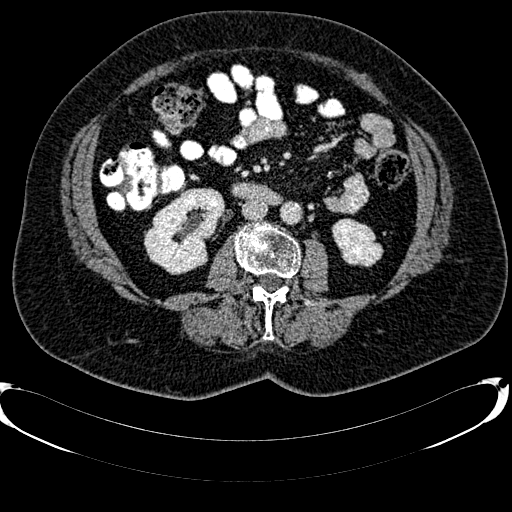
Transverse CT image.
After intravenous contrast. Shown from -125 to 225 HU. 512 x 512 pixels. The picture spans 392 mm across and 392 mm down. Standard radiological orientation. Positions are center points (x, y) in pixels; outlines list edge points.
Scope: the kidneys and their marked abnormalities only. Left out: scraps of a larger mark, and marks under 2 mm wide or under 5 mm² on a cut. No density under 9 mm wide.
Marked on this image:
Right kidney tissue: outline (190, 189) (211, 189) (218, 192) (224, 202) (224, 210) (221, 216) (216, 221) (212, 233) (206, 238) (202, 239) (206, 252) (205, 263) (182, 274) (175, 274) (156, 263) (147, 253) (146, 246) (144, 245) (147, 232) (153, 226) (154, 217) (163, 208) (165, 208) (172, 201) (177, 199) (184, 192). Left kidney tissue: outline (344, 219) (353, 220) (361, 225) (368, 227) (372, 231) (374, 240) (379, 244) (382, 249) (381, 256) (377, 261) (372, 264) (361, 265) (349, 263) (345, 260) (343, 252) (335, 240) (333, 231) (333, 226) (337, 222), cut through its lower pole.
No focal abnormality is marked in the left kidney on this image.